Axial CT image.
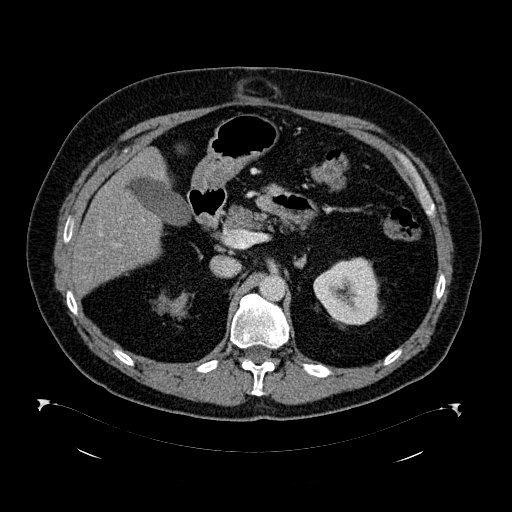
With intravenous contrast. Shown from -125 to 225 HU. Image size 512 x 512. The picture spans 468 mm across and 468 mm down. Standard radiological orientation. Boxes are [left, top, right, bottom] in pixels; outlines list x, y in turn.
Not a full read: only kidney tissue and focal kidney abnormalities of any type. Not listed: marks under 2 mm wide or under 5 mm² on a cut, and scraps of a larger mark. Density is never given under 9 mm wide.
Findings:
Right kidney tissue: [170, 292, 187, 307], at the level of its upper pole. The left renal parenchyma is at [311, 255, 381, 327], cut through its upper pole.
No lesion is recorded in either kidney on this cut.